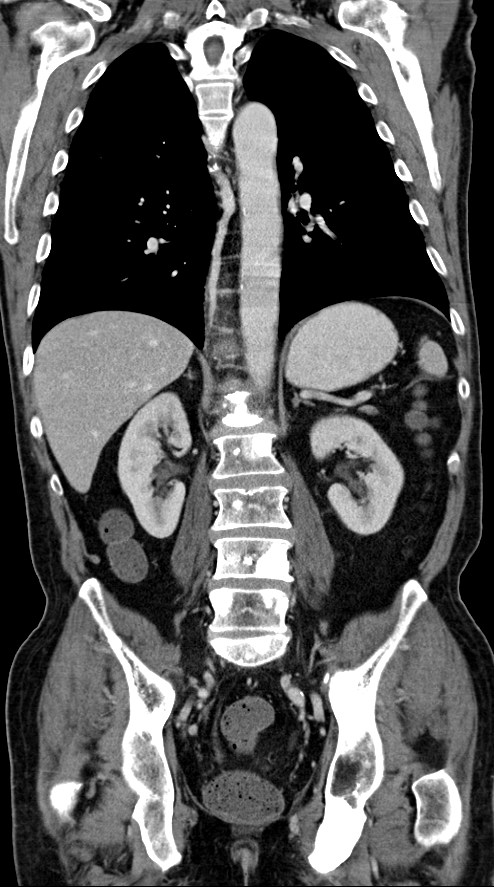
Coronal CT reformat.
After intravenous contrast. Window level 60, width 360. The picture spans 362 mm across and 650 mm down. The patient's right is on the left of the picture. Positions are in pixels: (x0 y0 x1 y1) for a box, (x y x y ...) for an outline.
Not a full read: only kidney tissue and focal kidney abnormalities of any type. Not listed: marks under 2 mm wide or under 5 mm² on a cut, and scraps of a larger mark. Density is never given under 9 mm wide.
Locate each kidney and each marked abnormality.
Right kidney (116 391 193 541). Left kidney tissue: (308 413 406 537).
No focal abnormality is marked in either kidney on this image.